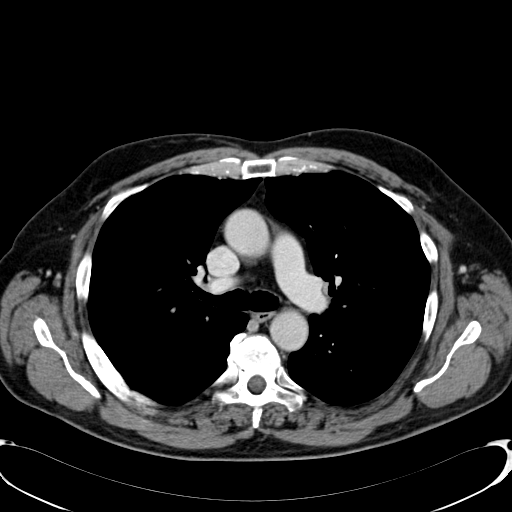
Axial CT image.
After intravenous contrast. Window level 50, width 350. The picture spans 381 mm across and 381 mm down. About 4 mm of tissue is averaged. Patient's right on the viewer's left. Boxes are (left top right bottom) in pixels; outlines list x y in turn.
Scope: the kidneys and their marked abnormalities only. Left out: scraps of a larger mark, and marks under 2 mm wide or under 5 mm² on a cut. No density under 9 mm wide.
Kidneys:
The slice lies above the level of the kidneys, by about 19 cm; no kidney tissue is cut.